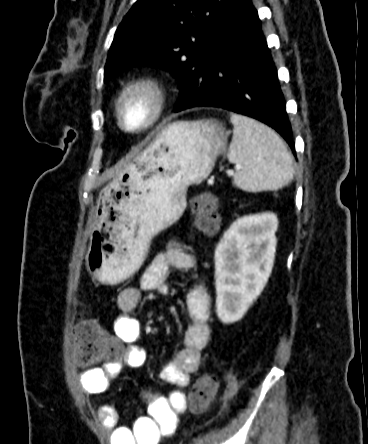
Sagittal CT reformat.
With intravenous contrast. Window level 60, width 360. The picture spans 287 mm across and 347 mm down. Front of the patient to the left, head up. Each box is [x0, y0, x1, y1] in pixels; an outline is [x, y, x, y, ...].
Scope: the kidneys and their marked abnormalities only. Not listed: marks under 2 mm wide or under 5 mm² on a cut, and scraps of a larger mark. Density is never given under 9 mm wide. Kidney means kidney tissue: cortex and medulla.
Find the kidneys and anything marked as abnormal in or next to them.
The left renal parenchyma is at [212, 210, 280, 326].
No focal abnormality is marked in the left kidney on this image.